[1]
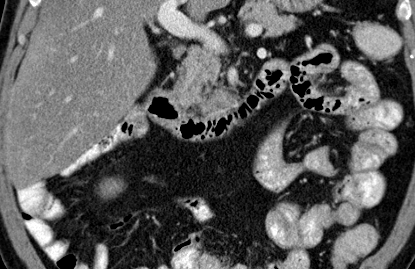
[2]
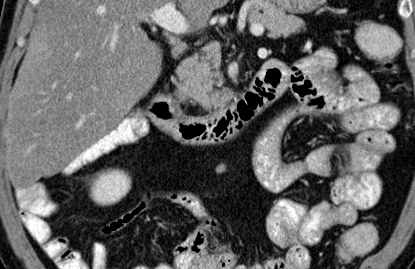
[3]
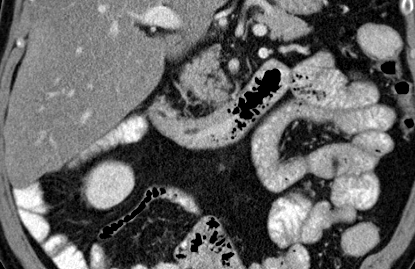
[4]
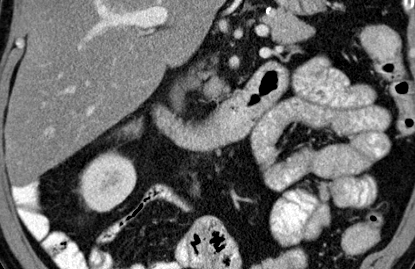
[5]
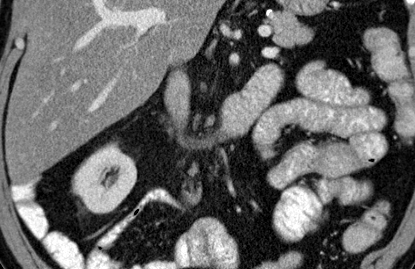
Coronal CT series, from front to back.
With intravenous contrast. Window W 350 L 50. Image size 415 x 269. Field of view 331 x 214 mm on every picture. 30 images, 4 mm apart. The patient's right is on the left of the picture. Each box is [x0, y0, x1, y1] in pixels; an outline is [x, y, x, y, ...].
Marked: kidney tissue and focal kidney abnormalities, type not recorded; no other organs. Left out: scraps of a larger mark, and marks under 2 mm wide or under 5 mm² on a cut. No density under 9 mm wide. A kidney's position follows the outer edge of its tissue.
Right kidney: first seen on image 2. Image 2: right kidney [89, 168, 131, 207]. No abnormality is marked on images 1 to 5.
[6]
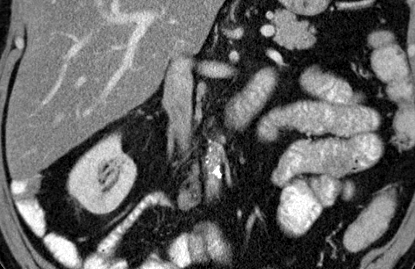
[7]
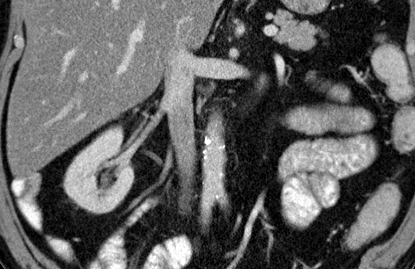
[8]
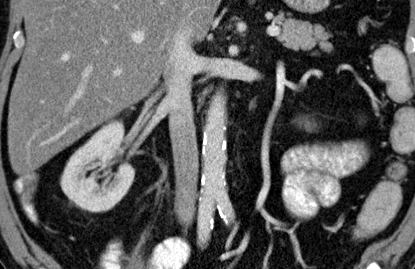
Image 7: right kidney [62, 125, 136, 216]. Images 6 to 8: no abnormality recorded.
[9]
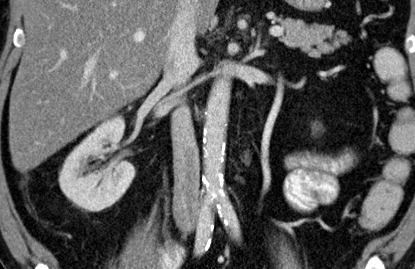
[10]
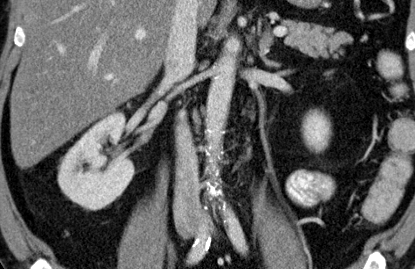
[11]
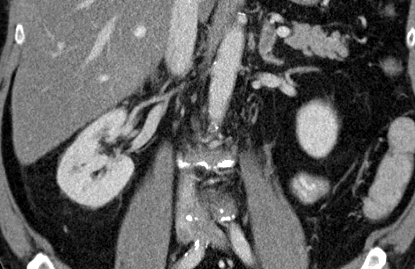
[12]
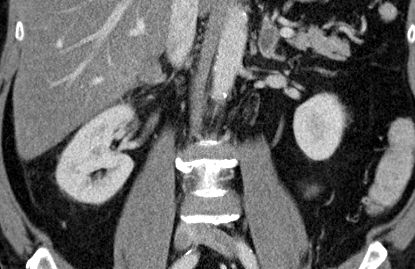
Left kidney: first seen on image 10. Image 11: right kidney [55, 107, 136, 210] and left kidney [295, 101, 340, 160]. Images 9 to 12: no abnormality recorded.
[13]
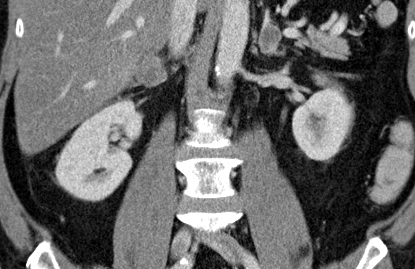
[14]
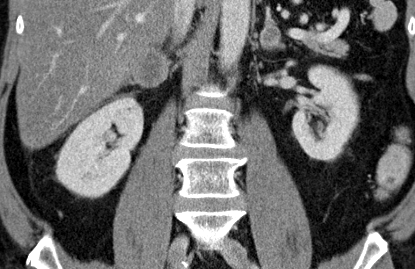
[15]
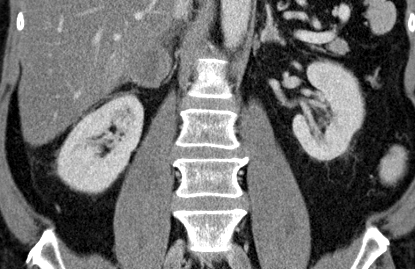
On image 15, right kidney [56, 92, 146, 195] and left kidney [291, 59, 366, 163]. Images 13 to 15: no abnormality recorded.
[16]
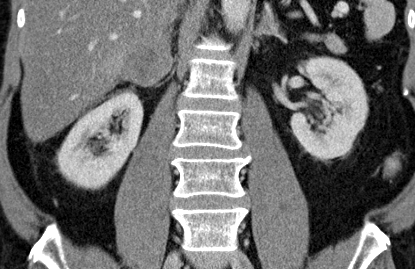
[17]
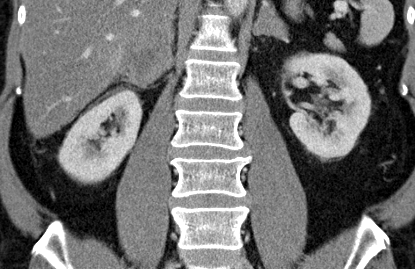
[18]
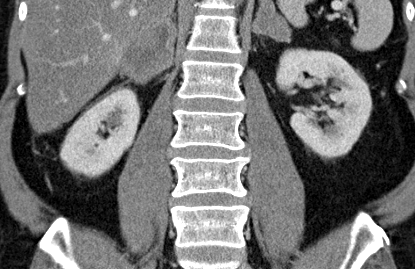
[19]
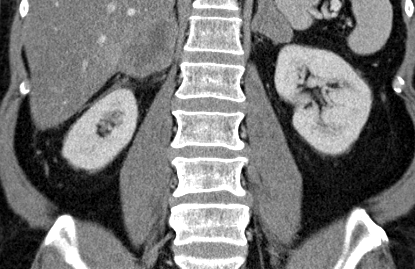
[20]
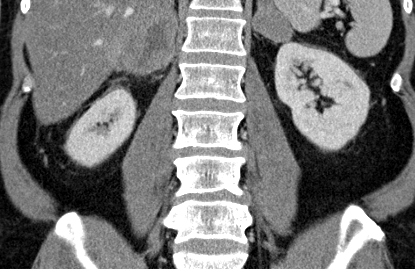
Image 16: right kidney [57, 89, 145, 190] and left kidney [289, 55, 369, 161]. No abnormality is marked on images 16 to 20.
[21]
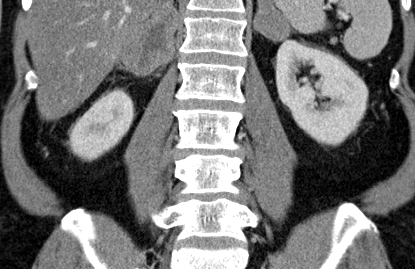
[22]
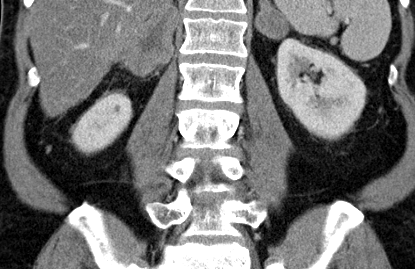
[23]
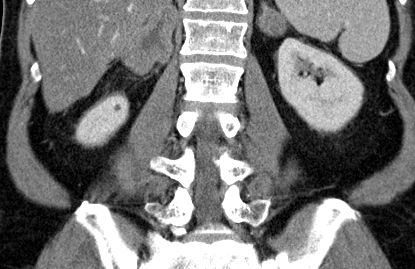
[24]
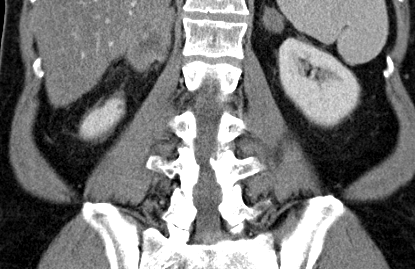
Image 23: right kidney [74, 94, 130, 148] and left kidney [276, 36, 366, 132]. No abnormality is marked on images 21 to 24.
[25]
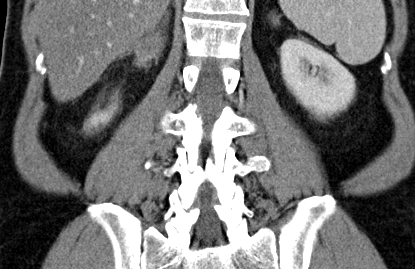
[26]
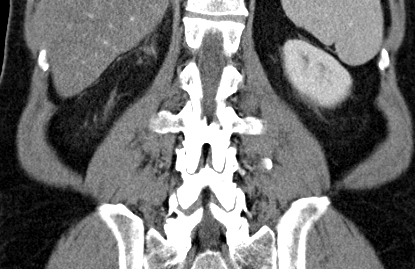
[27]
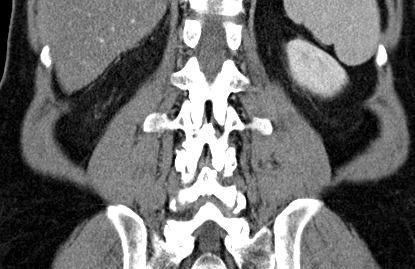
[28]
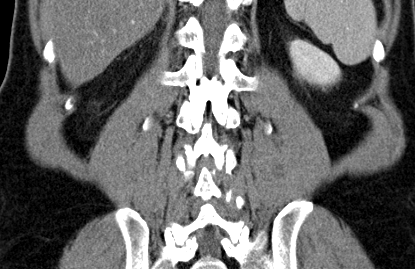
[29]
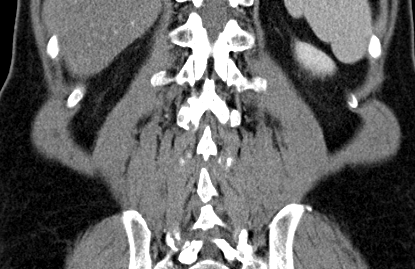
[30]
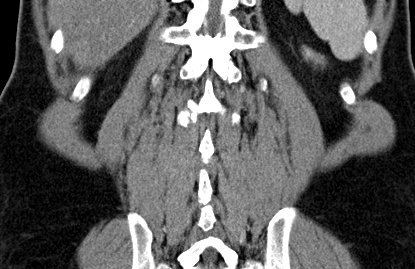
On image 29, left kidney [293, 40, 336, 76]. Images 25 to 30: no abnormality recorded. Right kidney: last seen on image 25. Left kidney: last seen on image 30.
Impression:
Right kidney: about 12.5 cm long, about 200 mL of kidney tissue, no marked abnormalities.
Left kidney: about 12 cm long, about 190 mL of kidney tissue, no marked abnormalities.